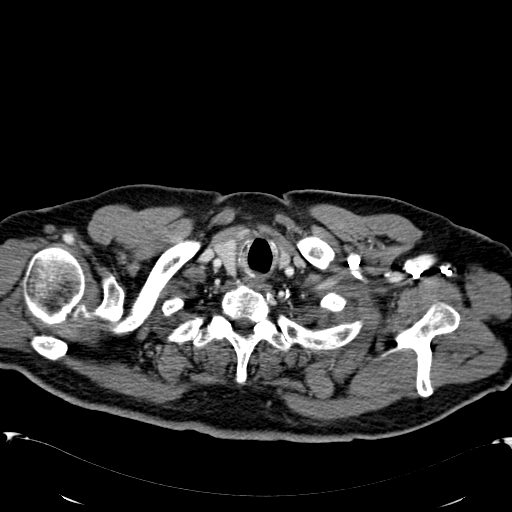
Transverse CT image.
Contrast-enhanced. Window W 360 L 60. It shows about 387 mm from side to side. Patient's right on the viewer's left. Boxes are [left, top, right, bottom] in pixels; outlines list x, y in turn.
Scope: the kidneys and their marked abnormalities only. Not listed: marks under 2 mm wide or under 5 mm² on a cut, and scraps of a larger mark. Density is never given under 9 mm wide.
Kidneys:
No kidney is on this slice, which lies about 25 cm above the level of the kidneys.